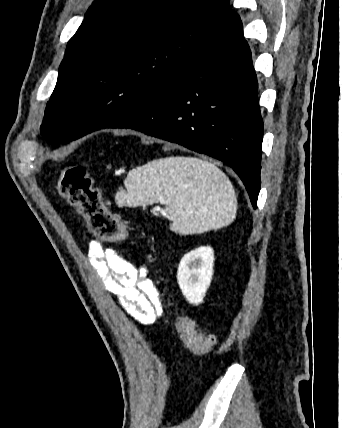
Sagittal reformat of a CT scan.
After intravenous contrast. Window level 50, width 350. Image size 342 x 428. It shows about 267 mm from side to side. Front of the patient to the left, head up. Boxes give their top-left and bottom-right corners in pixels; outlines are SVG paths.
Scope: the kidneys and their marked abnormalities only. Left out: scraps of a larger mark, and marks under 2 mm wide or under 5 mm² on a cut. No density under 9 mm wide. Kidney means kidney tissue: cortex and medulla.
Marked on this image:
Left kidney tissue: x1=174 y1=244 x2=218 y2=306.
No abnormality is recorded in the left kidney on this cut.